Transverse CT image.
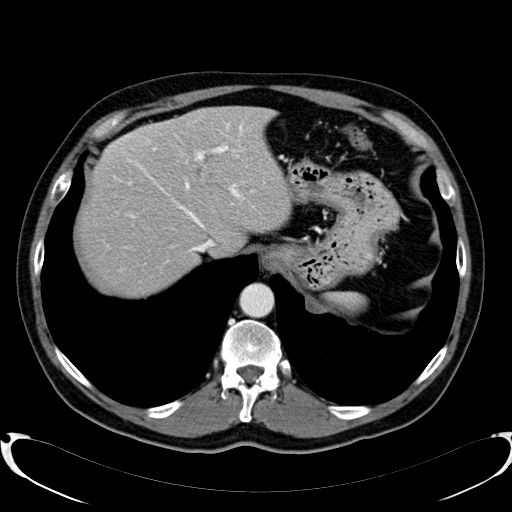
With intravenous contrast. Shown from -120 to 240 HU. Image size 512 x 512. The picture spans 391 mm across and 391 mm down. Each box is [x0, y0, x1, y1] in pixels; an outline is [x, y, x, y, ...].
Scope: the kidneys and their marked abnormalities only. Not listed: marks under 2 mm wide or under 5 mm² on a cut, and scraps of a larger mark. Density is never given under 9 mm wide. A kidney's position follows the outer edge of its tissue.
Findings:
The slice lies above the level of the kidney, by about 5 cm; no kidney tissue is cut.